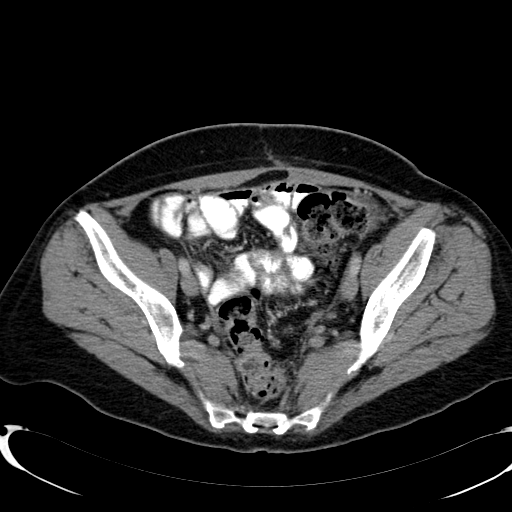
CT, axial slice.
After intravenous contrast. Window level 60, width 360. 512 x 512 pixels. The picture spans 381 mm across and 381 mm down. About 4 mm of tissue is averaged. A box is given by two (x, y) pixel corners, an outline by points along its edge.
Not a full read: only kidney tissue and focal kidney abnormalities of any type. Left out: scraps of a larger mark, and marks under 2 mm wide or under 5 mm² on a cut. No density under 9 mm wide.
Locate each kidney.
No kidney is on this slice, which lies roughly 10 cm below the level of the kidneys.
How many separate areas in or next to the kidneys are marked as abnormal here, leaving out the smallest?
None.